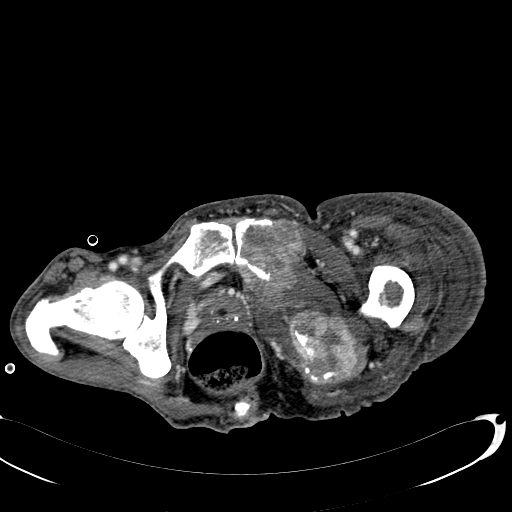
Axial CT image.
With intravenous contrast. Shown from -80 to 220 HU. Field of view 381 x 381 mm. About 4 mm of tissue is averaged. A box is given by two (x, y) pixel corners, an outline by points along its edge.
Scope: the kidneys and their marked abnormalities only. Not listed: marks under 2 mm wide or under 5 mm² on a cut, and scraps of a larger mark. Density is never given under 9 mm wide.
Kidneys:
No kidney is on this slice, which lies roughly 15 cm below the level of the kidney.